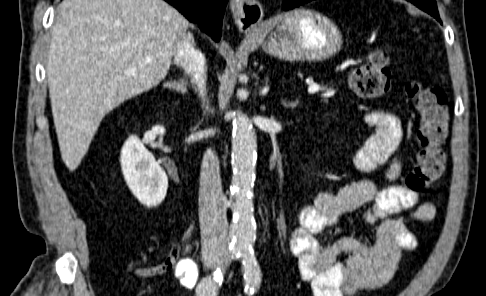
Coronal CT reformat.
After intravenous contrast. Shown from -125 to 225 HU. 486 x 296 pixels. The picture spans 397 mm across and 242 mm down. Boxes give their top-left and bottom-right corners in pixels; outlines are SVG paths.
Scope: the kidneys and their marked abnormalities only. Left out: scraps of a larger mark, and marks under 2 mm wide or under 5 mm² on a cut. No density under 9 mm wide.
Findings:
Right kidney x1=119 y1=132 x2=169 y2=210. The left kidney is not seen on this cut.
No focal abnormality is marked in the right kidney on this image.